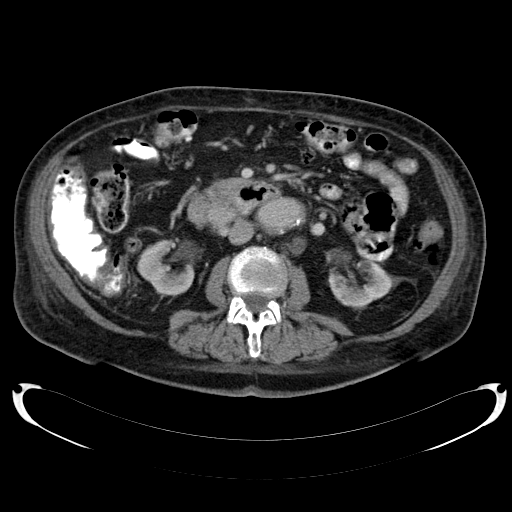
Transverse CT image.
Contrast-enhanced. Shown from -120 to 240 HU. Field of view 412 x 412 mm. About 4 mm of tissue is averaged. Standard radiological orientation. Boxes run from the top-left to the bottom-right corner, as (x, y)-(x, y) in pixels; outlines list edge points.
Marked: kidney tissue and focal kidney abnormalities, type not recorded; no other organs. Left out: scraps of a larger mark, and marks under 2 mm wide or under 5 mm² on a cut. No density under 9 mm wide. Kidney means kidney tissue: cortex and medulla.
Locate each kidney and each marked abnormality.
Right kidney tissue: (136, 239)-(196, 298). Left kidney tissue: outline (371, 262) (382, 267) (386, 274) (389, 276) (391, 281) (391, 288) (388, 295) (376, 299) (375, 301) (371, 302) (365, 307) (357, 308) (345, 306) (333, 295) (331, 287) (328, 283) (329, 275) (332, 274) (335, 276) (343, 276) (336, 283) (336, 286) (338, 288) (340, 286) (340, 283) (344, 281) (344, 278) (347, 278) (350, 285) (362, 287) (364, 285) (367, 285) (369, 282) (370, 277) (368, 271) (371, 269).
The left kidney has an abnormality of 7 by 4 mm, anteromedial part, at (329, 266)-(339, 276). The left kidney has an abnormality of 8 by 5 mm, medial part, at (335, 278)-(345, 289). 11 by 10 mm abnormality of the left kidney, anterior part, at (359, 260)-(372, 273); about 15 HU inside, close to water in density.